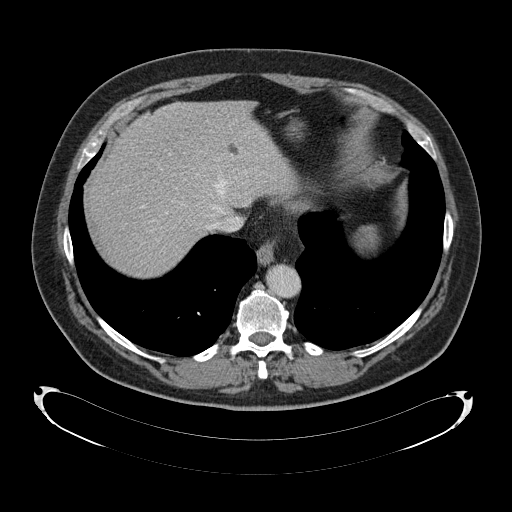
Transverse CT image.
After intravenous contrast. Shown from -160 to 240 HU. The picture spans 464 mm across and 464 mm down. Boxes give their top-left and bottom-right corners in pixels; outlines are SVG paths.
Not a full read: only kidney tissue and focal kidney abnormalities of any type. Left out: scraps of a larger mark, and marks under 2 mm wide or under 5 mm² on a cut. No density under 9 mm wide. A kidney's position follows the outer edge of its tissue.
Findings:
This slice is about 6 cm above the level of the kidneys and shows no kidney.